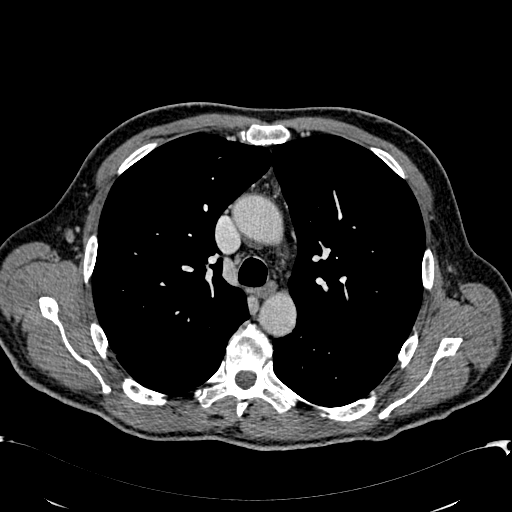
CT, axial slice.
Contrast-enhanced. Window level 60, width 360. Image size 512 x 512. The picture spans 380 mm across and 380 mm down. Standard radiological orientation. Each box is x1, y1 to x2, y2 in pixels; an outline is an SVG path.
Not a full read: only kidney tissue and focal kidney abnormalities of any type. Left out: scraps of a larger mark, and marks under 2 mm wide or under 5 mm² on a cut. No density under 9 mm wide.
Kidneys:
No kidney is on this slice, which lies about 16 cm above the level of the kidneys.